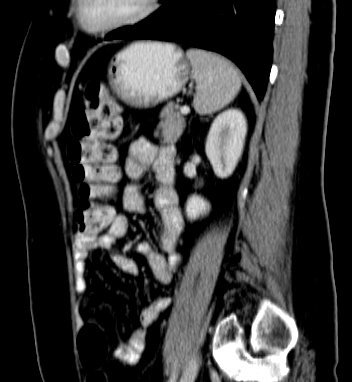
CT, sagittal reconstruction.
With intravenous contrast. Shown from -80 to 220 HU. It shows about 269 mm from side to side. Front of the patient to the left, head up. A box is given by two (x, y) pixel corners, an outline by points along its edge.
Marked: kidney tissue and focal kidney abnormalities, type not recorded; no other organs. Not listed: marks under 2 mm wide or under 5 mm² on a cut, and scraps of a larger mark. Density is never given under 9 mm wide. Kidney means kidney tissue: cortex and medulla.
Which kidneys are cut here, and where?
Left kidney tissue: in two parts, outline (192, 194) (199, 194) (205, 198) (209, 203) (210, 208) (206, 215) (203, 217) (197, 218) (194, 221) (190, 221) (186, 215) (186, 204) (188, 199) and outline (229, 109) (237, 109) (242, 112) (245, 116) (247, 131) (242, 155) (236, 168) (231, 175) (227, 178) (221, 179) (215, 174) (209, 162) (206, 153) (206, 141) (209, 130) (216, 117) (225, 110).
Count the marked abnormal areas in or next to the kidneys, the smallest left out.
None.
No focal lesion is recorded in the left kidney on this cut.